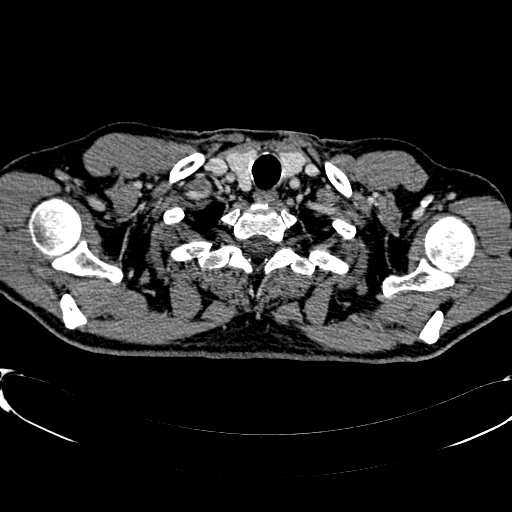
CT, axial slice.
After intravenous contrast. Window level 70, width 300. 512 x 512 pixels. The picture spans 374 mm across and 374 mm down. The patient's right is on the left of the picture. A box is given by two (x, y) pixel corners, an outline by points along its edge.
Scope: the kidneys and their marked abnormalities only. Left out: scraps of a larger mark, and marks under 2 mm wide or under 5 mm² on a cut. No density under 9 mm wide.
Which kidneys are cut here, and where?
The slice lies above the level of the kidneys, by about 26 cm; no kidney tissue is cut.
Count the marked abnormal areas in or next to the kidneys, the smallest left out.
None.